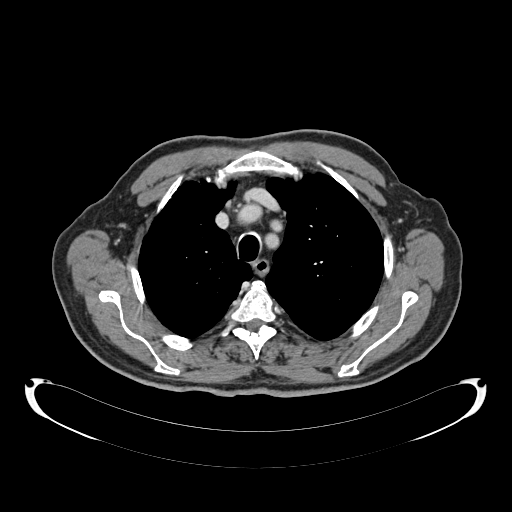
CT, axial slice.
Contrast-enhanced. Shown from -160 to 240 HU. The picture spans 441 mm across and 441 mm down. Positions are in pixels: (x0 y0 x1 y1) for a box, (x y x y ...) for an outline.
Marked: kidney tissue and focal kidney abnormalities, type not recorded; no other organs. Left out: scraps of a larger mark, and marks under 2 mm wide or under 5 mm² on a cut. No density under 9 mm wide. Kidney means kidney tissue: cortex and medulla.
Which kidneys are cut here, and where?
The slice lies above the level of the kidneys, by about 22 cm; no kidney tissue is cut.
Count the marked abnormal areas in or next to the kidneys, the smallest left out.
None.